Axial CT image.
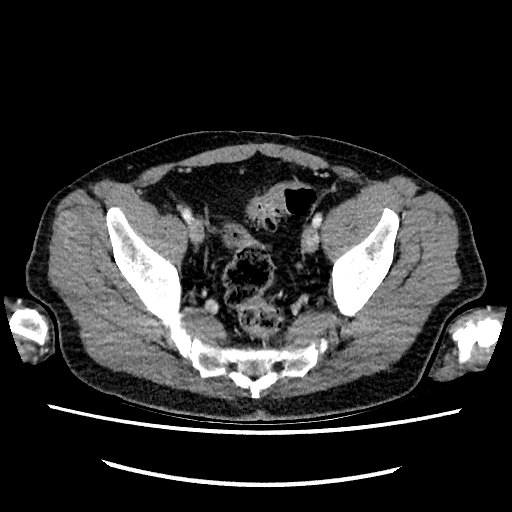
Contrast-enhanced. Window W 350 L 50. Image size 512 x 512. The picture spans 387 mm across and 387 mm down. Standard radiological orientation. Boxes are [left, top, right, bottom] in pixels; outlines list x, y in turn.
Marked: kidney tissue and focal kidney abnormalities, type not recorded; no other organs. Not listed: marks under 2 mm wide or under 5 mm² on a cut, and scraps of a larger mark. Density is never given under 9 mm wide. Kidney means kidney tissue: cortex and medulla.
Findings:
No kidney is on this slice, which lies about 14 cm below the level of the kidney.